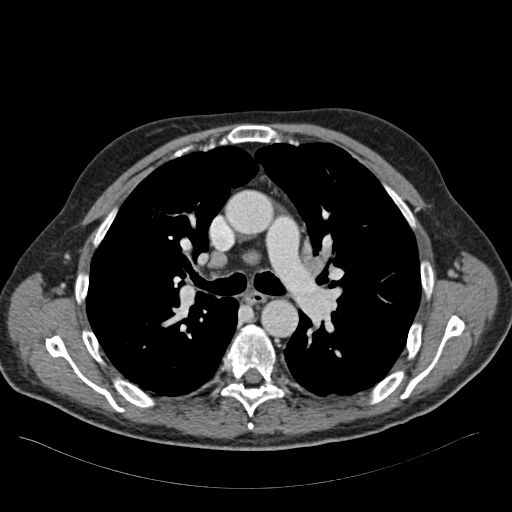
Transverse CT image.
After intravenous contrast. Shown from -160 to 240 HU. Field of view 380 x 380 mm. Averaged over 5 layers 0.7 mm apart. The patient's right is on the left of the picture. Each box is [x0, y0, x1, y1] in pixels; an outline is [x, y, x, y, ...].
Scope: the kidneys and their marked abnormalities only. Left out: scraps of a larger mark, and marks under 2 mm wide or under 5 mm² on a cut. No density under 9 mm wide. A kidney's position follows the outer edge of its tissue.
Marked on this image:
This slice is roughly 17 cm above the level of the kidneys and shows no kidney.